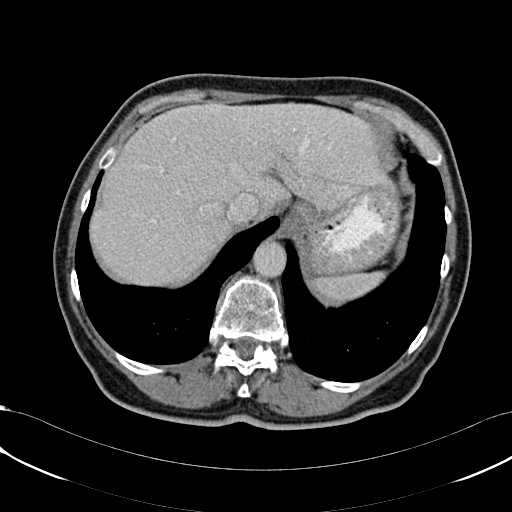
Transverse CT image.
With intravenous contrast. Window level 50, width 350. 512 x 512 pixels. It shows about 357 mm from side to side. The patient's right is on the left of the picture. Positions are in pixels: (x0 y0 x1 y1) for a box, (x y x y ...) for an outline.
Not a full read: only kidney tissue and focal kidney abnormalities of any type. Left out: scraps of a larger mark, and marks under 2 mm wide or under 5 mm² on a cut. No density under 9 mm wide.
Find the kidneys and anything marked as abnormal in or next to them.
This slice is roughly 5 cm above the level of the kidneys and shows no kidney.